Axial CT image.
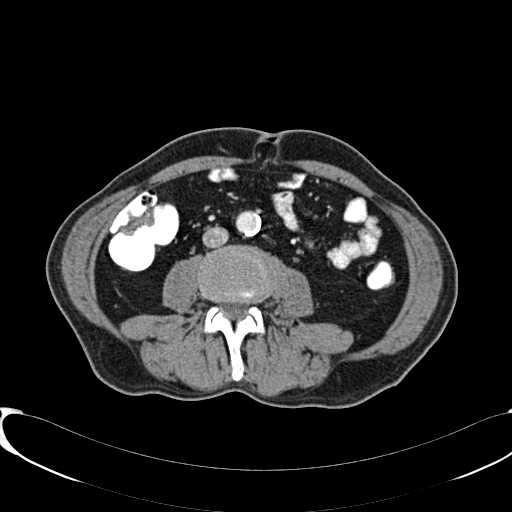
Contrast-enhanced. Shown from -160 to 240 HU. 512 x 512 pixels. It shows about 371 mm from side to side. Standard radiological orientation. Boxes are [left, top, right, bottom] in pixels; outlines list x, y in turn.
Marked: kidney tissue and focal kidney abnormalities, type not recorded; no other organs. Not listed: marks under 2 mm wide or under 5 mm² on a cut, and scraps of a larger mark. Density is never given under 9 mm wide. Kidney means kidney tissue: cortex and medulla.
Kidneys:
This slice is less than 3 cm below the level of the kidneys and shows no kidney.